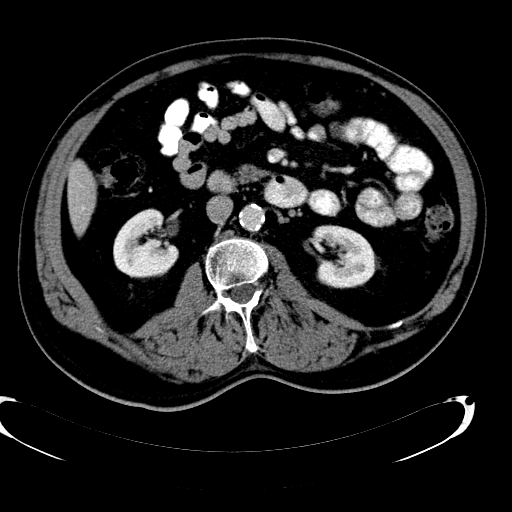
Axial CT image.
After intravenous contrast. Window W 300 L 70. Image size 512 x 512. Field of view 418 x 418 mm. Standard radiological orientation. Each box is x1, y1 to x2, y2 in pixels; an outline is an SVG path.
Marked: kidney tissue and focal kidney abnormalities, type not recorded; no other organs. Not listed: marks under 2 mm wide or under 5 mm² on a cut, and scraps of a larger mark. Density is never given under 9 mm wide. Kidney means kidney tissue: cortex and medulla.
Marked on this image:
The right renal parenchyma is at x1=111 y1=207 x2=180 y2=280; the slice crosses its mid portion. The left renal parenchyma is at x1=311 y1=223 x2=377 y2=290.
No focal abnormality is marked in the left kidney on this image.